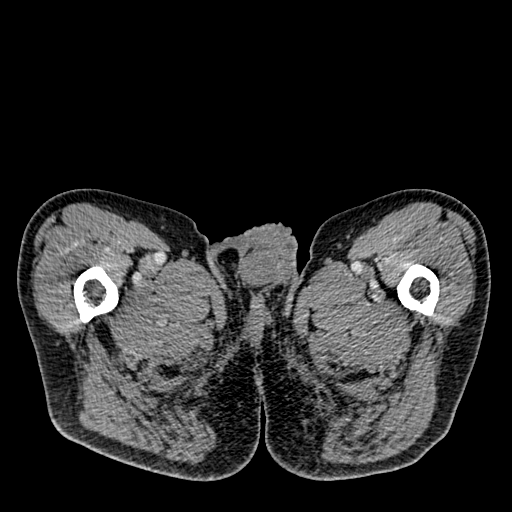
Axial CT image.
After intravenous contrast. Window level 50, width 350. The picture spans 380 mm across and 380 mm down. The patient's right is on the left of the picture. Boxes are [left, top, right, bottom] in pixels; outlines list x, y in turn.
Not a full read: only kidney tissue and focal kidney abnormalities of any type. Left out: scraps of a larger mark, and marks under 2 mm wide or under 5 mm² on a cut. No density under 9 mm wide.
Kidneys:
This slice is about 25 cm below the level of the kidney and shows no kidney.